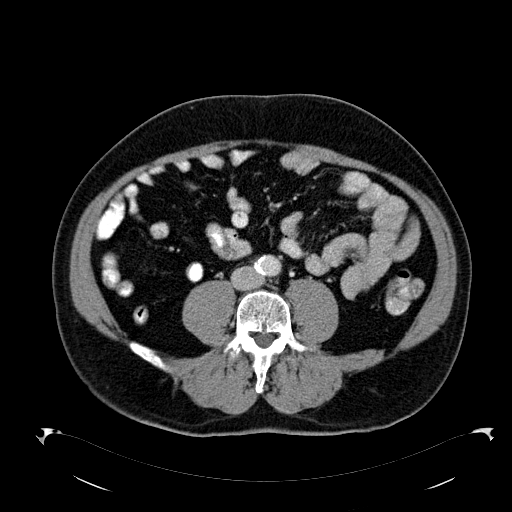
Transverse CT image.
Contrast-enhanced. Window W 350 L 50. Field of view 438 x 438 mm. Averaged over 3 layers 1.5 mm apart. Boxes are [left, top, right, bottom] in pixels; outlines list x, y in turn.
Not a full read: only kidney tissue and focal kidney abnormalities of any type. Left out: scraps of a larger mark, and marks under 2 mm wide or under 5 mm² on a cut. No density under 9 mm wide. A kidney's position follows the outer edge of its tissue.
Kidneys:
No kidney is on this slice, which lies less than 3 cm below the level of the kidneys.